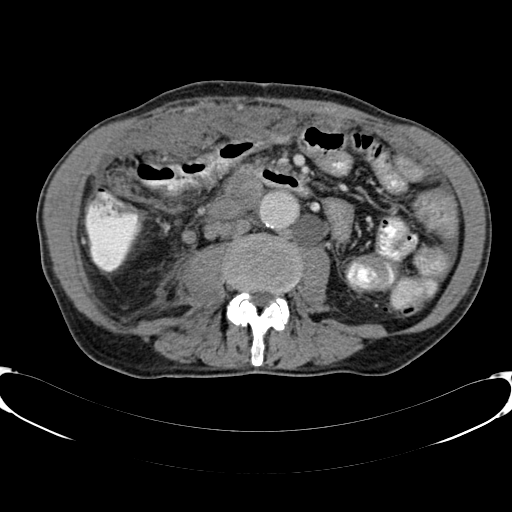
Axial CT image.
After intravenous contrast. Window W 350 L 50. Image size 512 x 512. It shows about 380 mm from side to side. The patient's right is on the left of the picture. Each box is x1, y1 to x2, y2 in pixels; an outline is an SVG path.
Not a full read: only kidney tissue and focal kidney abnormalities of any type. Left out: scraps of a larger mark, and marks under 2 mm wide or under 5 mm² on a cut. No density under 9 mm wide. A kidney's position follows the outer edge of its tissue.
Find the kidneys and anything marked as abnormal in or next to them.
The slice lies below the level of the kidneys, by less than 3 cm; no kidney tissue is cut.